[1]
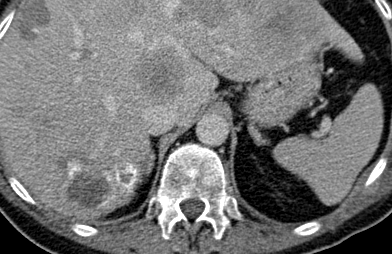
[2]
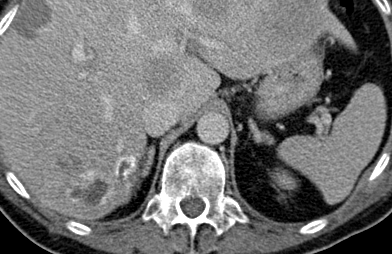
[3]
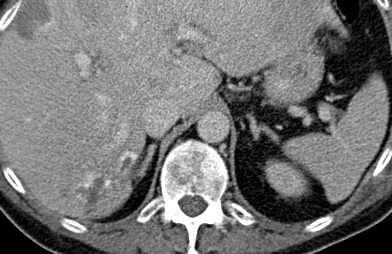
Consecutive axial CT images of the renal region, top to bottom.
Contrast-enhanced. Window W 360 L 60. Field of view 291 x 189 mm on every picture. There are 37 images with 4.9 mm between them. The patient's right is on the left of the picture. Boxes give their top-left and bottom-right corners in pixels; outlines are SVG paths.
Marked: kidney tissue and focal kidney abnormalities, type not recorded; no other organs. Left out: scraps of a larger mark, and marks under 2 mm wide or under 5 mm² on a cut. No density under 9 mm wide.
Left kidney: first seen on image 2. On image 2, left kidney x1=273 y1=169 x2=298 y2=192.
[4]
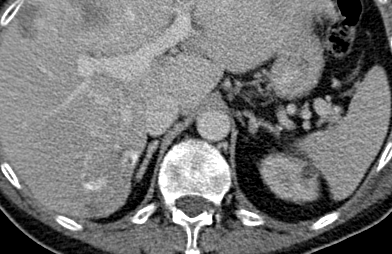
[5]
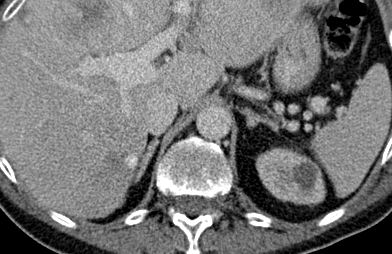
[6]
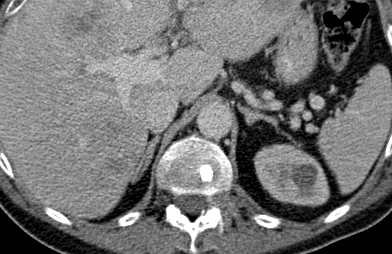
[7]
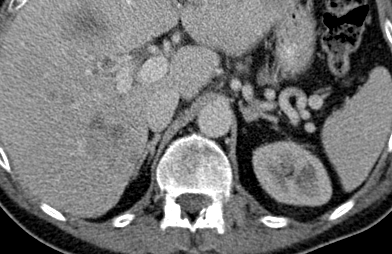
On image 6, left kidney x1=253 y1=143 x2=331 y2=208. Lesion of the left kidney, lateral upper third, 22 mm, seen from image 4 to 7; on image 6 it is at x1=290 y1=163 x2=319 y2=194; attenuation near 10 HU, near water density, lower than the kidney tissue beside it (about 85 HU).
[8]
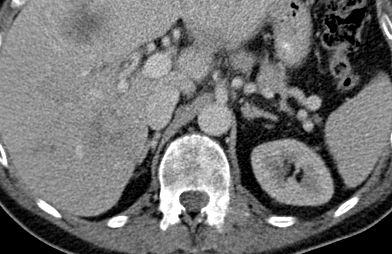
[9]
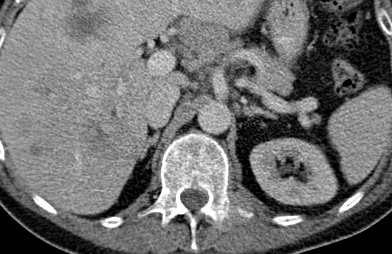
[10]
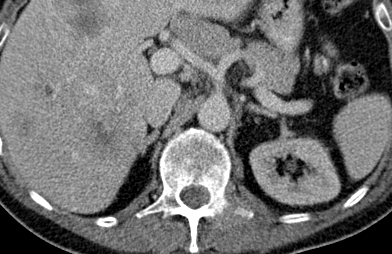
Image 10: left kidney x1=247 y1=137 x2=341 y2=207.
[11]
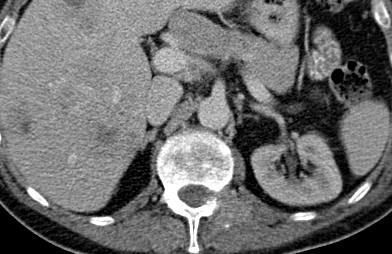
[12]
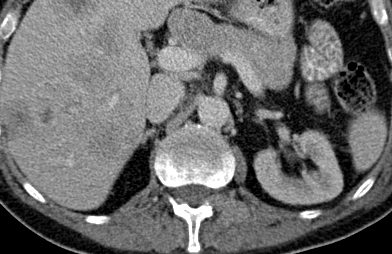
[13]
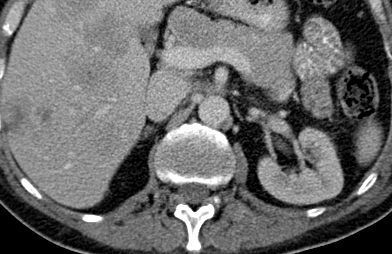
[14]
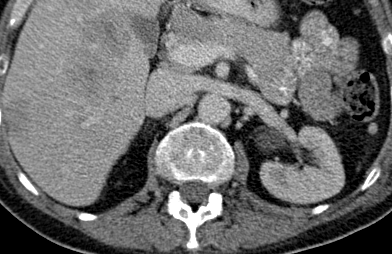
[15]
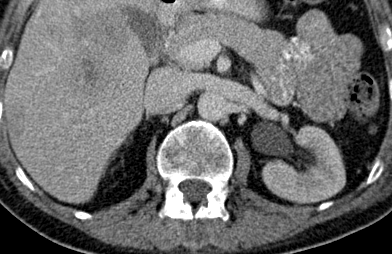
Image 13: left kidney x1=256 y1=124 x2=346 y2=206. Images 11 to 15: no lesion recorded.
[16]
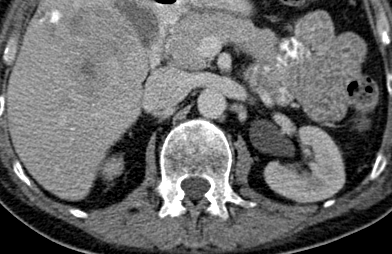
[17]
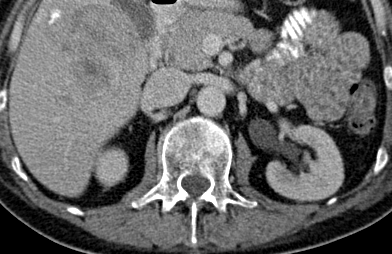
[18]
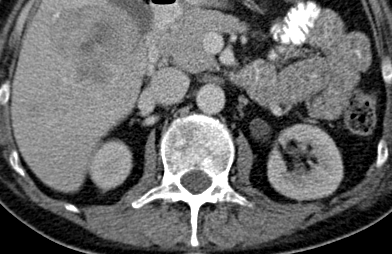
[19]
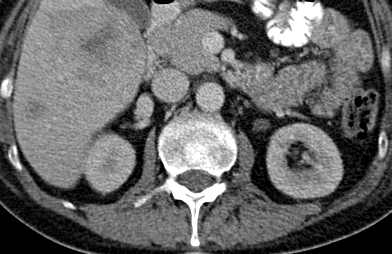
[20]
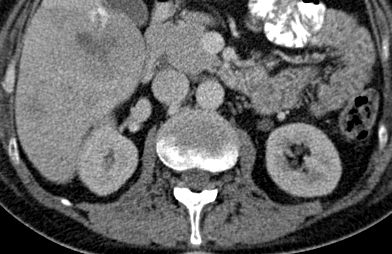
Right kidney: first seen on image 16. On image 17, right kidney x1=95 y1=148 x2=129 y2=188 and left kidney x1=265 y1=124 x2=346 y2=202. Images 16 to 20: no lesion recorded.
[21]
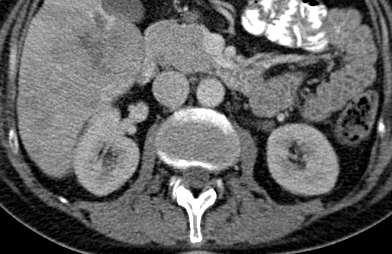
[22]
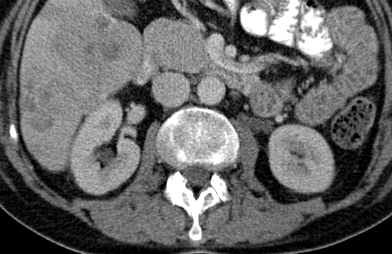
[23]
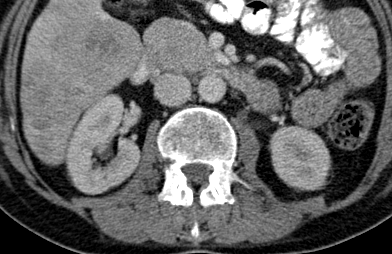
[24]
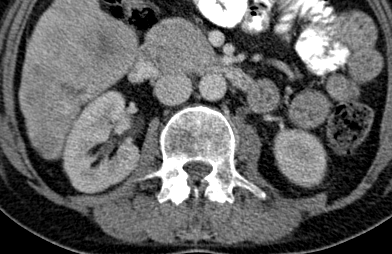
Image 24: right kidney x1=62 y1=91 x2=141 y2=195 and left kidney x1=273 y1=130 x2=330 y2=187. Images 21 to 24: no lesion recorded.
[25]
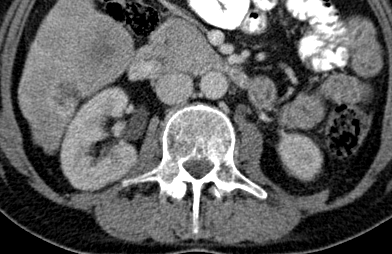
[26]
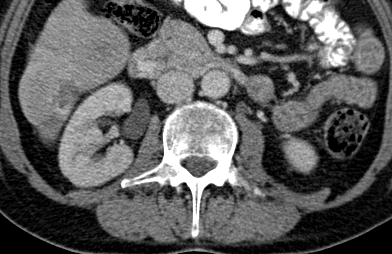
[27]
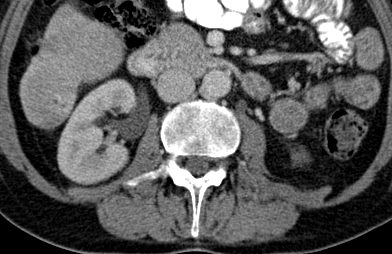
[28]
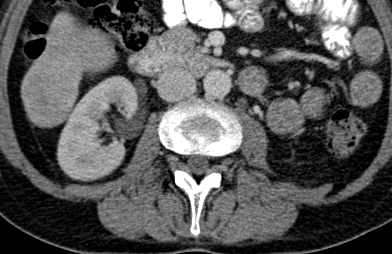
Image 27: right kidney x1=55 y1=78 x2=137 y2=186. No lesion is marked on images 25 to 28. The left kidney ends on image 26.
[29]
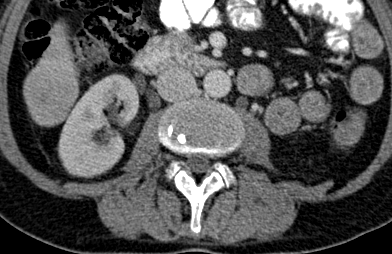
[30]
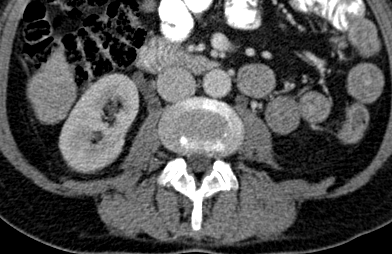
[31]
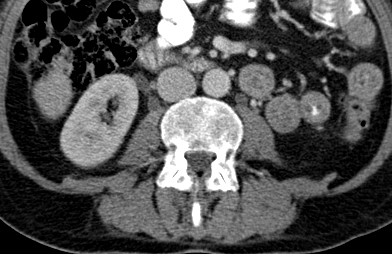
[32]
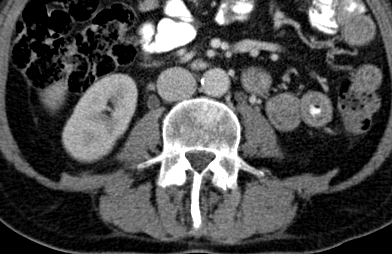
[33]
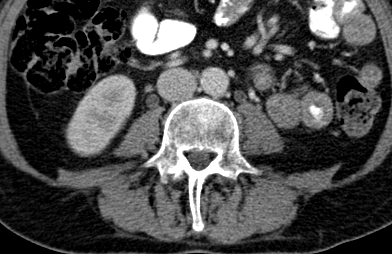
On image 30, right kidney x1=57 y1=72 x2=141 y2=174.
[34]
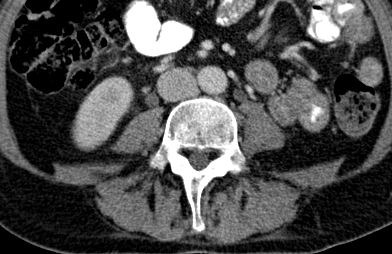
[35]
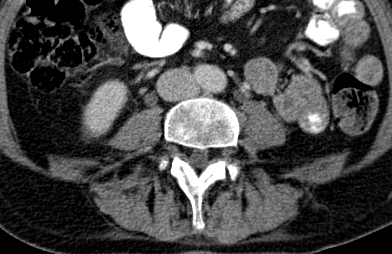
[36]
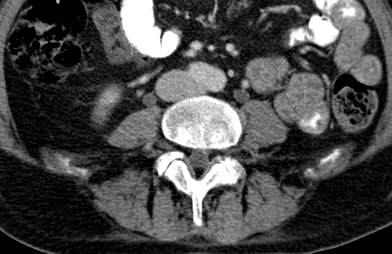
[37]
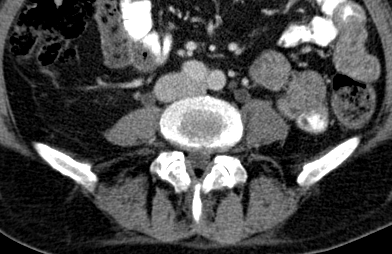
On image 34, right kidney x1=73 y1=76 x2=133 y2=152. No lesion is marked on images 34 to 37. Right kidney: last seen on image 36.
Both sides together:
Right kidney: about 12 cm long, about 180 mL of kidney tissue.
The left kidney measures about 12.5 cm from pole to pole (tissue volume about 200 mL), with one marked lesion.